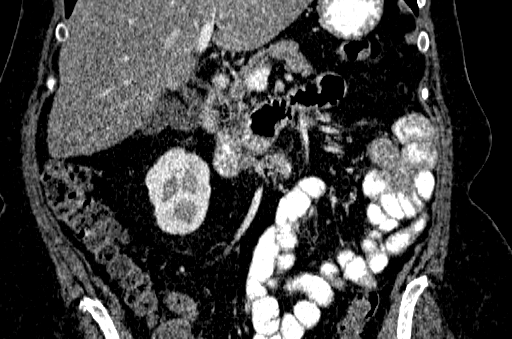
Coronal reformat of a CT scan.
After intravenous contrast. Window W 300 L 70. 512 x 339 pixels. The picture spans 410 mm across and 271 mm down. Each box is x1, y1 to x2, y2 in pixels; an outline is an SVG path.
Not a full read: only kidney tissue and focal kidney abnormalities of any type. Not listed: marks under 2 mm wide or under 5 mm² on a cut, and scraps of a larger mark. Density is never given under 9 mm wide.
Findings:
Right kidney tissue: outline M170 150H181L182 153H187L193 157H197L204 162L208 170L210 197L208 200V207L205 216L199 227L184 236H177L158 226V208L153 205V200L149 188V173L151 175L155 166L160 163L166 155L170 154Z. No left kidney on this image.
No focal abnormality is marked in the right kidney on this image.